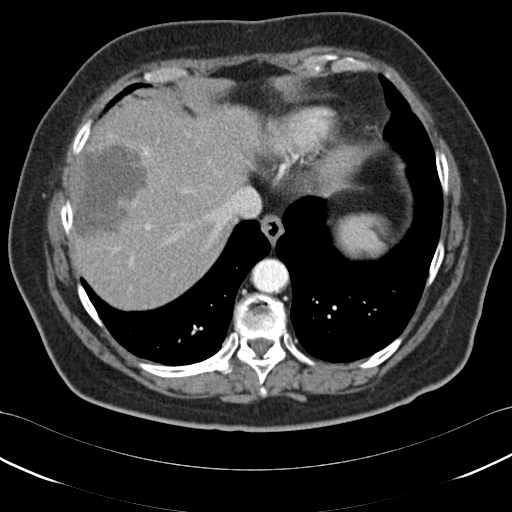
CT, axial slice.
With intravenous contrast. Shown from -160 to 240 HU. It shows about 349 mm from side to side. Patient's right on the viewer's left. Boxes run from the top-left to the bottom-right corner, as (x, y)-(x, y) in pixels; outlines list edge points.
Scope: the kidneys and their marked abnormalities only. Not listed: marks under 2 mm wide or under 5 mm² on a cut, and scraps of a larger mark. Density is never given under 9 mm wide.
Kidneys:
No kidney is on this slice, which lies about 3 cm above the level of the kidneys.